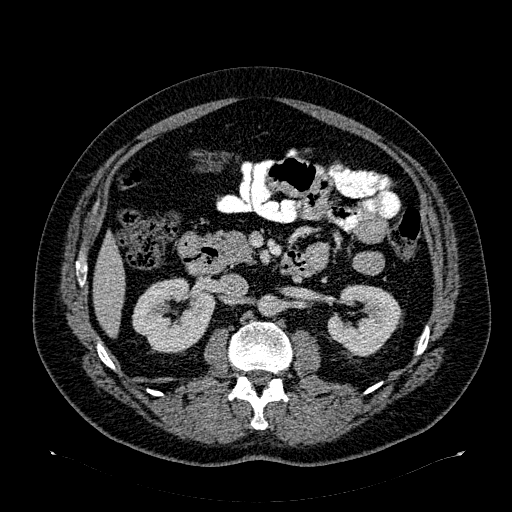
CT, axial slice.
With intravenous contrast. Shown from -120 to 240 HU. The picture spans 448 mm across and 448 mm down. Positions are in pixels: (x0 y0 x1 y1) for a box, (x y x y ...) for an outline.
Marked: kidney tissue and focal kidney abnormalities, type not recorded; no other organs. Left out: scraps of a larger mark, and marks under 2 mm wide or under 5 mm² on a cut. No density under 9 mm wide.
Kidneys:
The right renal parenchyma is at (130 277 217 354); the slice crosses its mid portion. The left renal parenchyma is at (326 284 403 358); the slice crosses its mid portion.
No focal abnormality is marked in the right kidney on this image.